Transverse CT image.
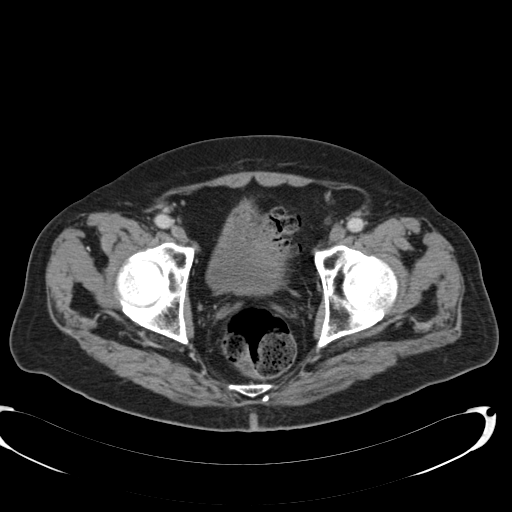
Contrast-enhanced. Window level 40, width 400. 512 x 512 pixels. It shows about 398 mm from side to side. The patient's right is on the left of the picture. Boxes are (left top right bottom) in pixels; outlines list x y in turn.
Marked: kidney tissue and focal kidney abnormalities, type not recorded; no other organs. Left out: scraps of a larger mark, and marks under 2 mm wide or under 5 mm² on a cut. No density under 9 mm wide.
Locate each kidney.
No kidney is on this slice, which lies about 17 cm below the level of the kidneys.
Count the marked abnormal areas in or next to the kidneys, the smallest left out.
None.